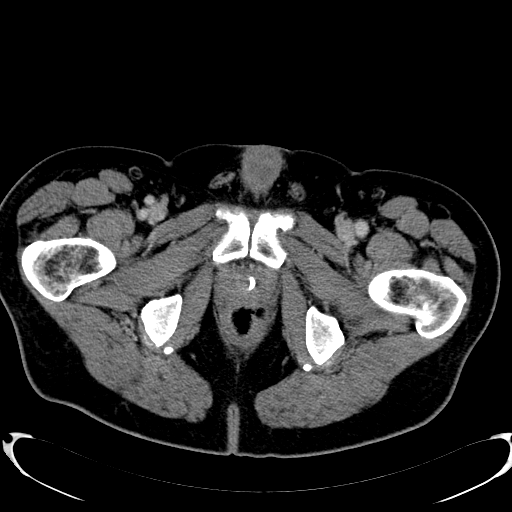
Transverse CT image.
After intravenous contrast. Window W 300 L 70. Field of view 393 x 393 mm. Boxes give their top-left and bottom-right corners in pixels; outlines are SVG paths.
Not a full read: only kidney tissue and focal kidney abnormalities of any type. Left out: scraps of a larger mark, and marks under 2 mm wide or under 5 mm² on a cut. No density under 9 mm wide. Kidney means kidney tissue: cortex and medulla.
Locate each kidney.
This slice is roughly 20 cm below the level of the kidneys and shows no kidney.
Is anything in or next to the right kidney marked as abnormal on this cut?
No.
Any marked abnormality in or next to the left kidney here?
No.